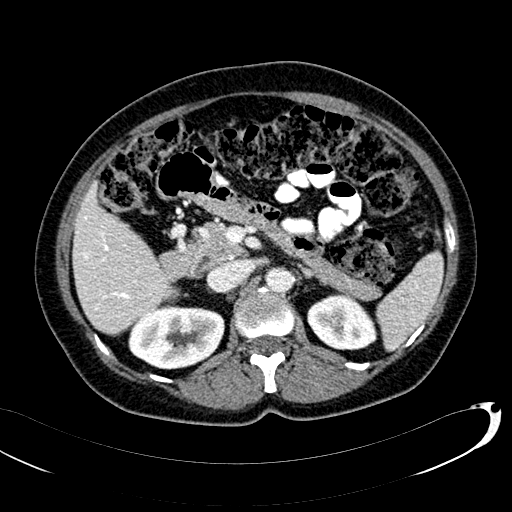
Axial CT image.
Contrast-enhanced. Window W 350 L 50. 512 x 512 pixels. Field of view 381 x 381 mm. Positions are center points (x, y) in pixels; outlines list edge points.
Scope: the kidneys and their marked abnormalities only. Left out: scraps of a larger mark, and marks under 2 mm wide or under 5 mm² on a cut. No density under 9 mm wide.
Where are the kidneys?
Right kidney tissue: outline (163, 308) (210, 310) (211, 312) (214, 312) (222, 317) (222, 319) (224, 320) (224, 331) (222, 334) (221, 342) (220, 340) (218, 347) (215, 351) (210, 356) (205, 357) (204, 359) (197, 361) (194, 364) (190, 364) (187, 367) (181, 367) (171, 370) (153, 367) (151, 364) (146, 363) (145, 361) (134, 355) (132, 350) (130, 349) (129, 344) (130, 333) (132, 332) (134, 325) (144, 314) (150, 313) (153, 310), cut through its upper pole. Left kidney tissue: outline (331, 296) (351, 297) (358, 304) (363, 306) (363, 308) (370, 316) (372, 322) (374, 323) (376, 331) (375, 341) (373, 341) (371, 344) (364, 348) (356, 350) (344, 350) (335, 349) (330, 345) (325, 344) (317, 336) (317, 334) (310, 327) (309, 322) (307, 320) (307, 313) (314, 304) (322, 301) (324, 298); the slice crosses its upper pole.
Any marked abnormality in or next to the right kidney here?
No. No focal lesion is recorded in the right kidney on this cut.
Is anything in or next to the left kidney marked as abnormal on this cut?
No. The left kidney shows no marked focal lesion here.